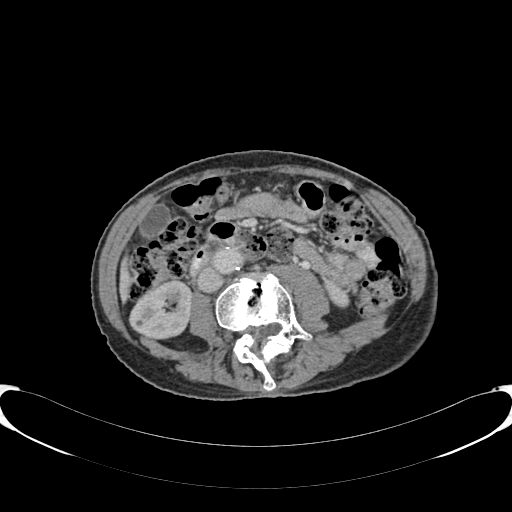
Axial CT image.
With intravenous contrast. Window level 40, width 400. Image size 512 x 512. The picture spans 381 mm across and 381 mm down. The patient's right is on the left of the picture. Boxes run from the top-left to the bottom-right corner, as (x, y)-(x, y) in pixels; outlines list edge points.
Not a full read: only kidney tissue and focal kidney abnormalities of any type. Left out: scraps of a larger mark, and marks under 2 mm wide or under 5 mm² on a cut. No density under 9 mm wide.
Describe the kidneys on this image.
Right kidney tissue: (128, 279)-(193, 342); the slice crosses its lower third. The left renal parenchyma is at (321, 276)-(352, 311); the slice crosses its lower third.
0.5 x 0.4 cm lesion of the right kidney, lateral part, at (135, 319)-(144, 327).
No focal abnormality is marked in the left kidney on this image.